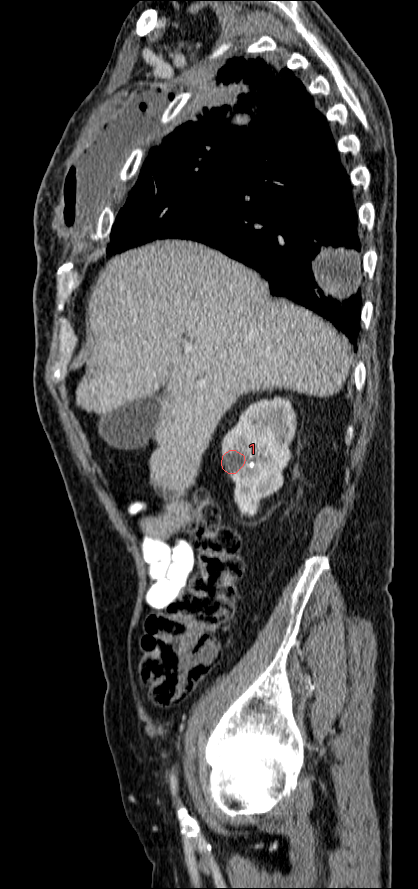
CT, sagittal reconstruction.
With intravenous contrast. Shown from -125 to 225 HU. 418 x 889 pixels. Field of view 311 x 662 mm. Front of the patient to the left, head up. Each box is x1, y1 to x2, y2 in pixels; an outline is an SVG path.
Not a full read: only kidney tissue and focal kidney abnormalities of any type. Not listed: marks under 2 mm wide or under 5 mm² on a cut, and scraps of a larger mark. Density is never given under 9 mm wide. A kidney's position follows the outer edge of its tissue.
Right kidney tissue: outline M273 397H284L287 399L291 403L296 413L297 432L289 448L291 451L290 460L283 471V480L281 488L277 492L266 498L260 504V510L256 514L253 516H243L239 510L238 503L234 498V481L229 473L231 471H236L241 466L243 462V458L235 452H230L223 457V439L226 433L236 424L237 420L243 413L252 407L255 403L267 401Z.
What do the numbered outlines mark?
1. 16 mm lesion of the right kidney, anterior part, attenuation near 25 HU, darker than the nearby kidney tissue (about 100 HU).